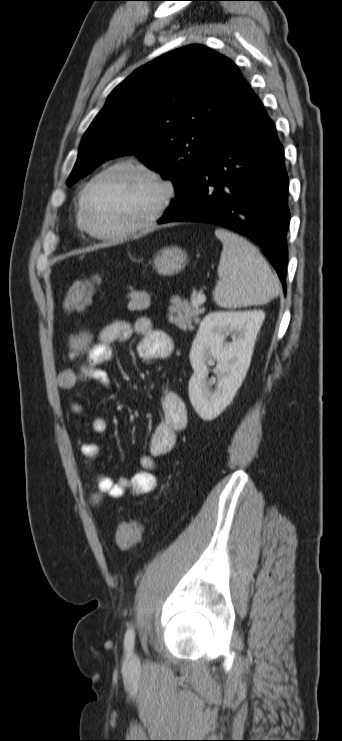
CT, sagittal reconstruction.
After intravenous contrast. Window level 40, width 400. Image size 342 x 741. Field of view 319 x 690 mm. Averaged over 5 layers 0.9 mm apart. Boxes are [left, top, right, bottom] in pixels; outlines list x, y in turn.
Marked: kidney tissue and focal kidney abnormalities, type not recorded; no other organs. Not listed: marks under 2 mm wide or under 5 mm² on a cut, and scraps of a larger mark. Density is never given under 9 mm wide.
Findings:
Left kidney tissue: outline [254, 310, 261, 311, 264, 315, 264, 321, 259, 330, 253, 348, 247, 375, 235, 397, 223, 412, 213, 420, 204, 420, 199, 417, 195, 408, 192, 405, 189, 396, 189, 382, 193, 376, 193, 368, 190, 361, 190, 351, 197, 333, 205, 317, 212, 313].
No focal abnormality is marked in the left kidney on this image.